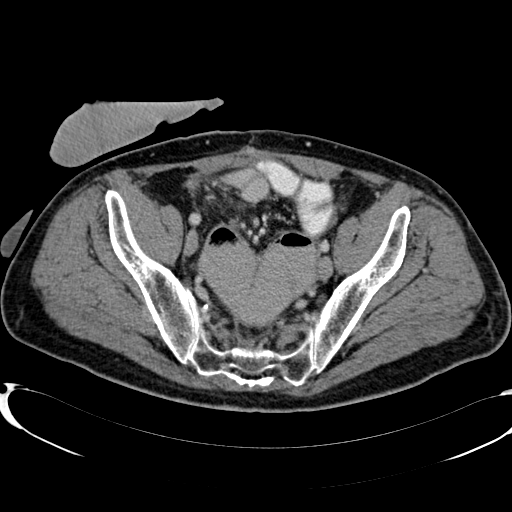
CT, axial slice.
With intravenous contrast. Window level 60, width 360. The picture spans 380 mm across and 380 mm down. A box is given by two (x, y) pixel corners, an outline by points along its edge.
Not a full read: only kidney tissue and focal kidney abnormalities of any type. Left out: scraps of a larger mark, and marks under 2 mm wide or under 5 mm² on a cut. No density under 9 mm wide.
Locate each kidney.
This slice is roughly 9 cm below the level of the kidney and shows no kidney.
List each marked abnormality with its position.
None.